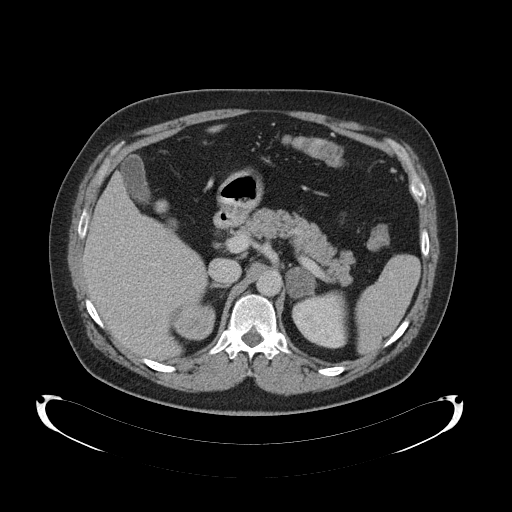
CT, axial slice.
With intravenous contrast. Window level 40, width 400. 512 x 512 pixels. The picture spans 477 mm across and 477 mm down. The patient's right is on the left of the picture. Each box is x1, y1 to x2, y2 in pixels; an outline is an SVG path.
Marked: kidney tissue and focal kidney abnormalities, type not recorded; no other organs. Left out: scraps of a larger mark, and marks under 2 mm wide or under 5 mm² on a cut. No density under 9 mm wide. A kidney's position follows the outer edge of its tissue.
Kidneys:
Right kidney x1=173 y1=304 x2=216 y2=341; the slice crosses its upper pole. The left renal parenchyma is at x1=291 y1=291 x2=347 y2=350, cut through its upper pole.
No focal abnormality is marked in either kidney on this image.